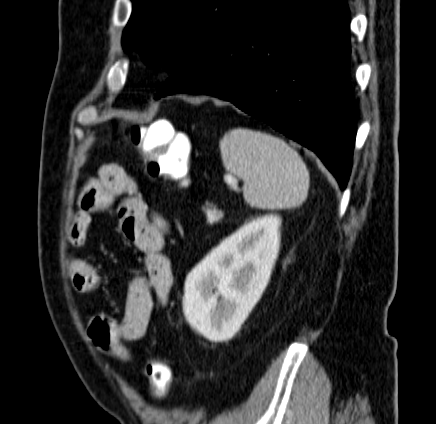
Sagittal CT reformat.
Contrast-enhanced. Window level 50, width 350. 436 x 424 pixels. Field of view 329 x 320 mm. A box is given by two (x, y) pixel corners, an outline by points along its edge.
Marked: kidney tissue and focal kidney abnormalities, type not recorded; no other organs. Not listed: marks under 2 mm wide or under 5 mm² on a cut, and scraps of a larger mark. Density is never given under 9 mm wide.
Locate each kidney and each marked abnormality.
The left renal parenchyma is at (181, 212)-(283, 344).
No focal abnormality is marked in the left kidney on this image.